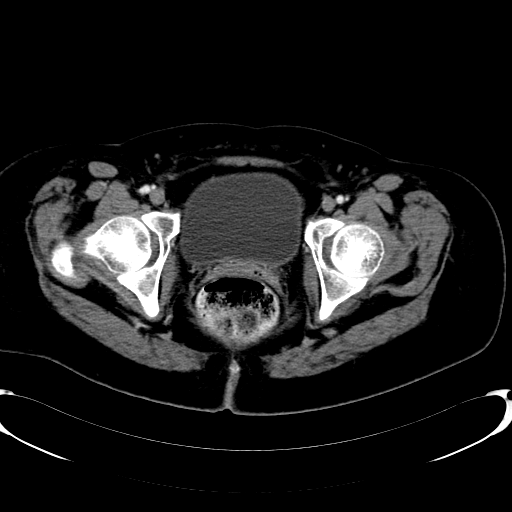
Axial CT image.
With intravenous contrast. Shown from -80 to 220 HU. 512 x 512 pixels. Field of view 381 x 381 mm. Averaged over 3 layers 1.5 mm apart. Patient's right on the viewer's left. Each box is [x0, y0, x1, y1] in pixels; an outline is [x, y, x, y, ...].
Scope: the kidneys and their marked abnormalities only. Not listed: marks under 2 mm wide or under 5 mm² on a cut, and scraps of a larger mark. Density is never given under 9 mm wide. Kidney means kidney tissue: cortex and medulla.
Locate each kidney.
The slice lies below the level of the kidneys, by roughly 16 cm; no kidney tissue is cut.
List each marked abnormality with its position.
None.